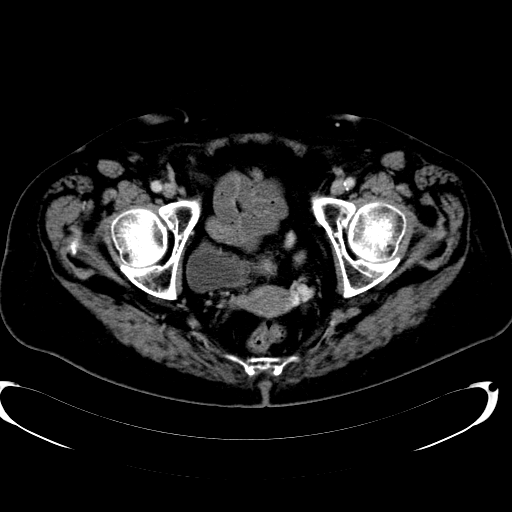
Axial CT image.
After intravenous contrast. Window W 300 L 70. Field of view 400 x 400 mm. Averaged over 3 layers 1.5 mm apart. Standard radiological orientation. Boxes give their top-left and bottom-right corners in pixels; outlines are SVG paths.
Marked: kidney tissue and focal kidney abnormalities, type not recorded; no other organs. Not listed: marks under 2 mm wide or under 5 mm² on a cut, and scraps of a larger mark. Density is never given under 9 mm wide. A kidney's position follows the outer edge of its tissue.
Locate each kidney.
This slice is roughly 13 cm below the level of the kidneys and shows no kidney.
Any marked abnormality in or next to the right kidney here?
No.
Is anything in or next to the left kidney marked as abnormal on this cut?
No.